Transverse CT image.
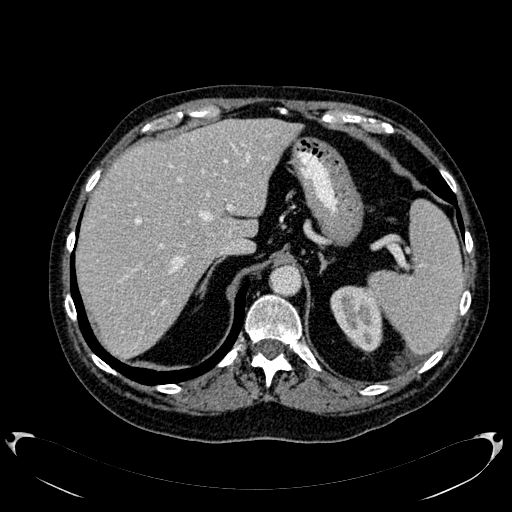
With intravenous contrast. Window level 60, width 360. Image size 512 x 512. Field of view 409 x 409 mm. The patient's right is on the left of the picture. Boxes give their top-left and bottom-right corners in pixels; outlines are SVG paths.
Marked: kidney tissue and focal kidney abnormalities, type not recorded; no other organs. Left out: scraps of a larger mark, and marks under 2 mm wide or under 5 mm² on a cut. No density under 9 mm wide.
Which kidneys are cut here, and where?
The right kidney is not seen on this cut. Left kidney tissue: outline M344 287L367 289L369 296L377 303L379 311L381 312L382 342L376 349H374L371 352L363 351L356 344H354L353 341L349 339L348 336L339 327L337 320L334 317L332 306L330 305V298L338 289Z.
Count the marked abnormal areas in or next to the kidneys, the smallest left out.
None.
No lesion is recorded in the left kidney on this cut.